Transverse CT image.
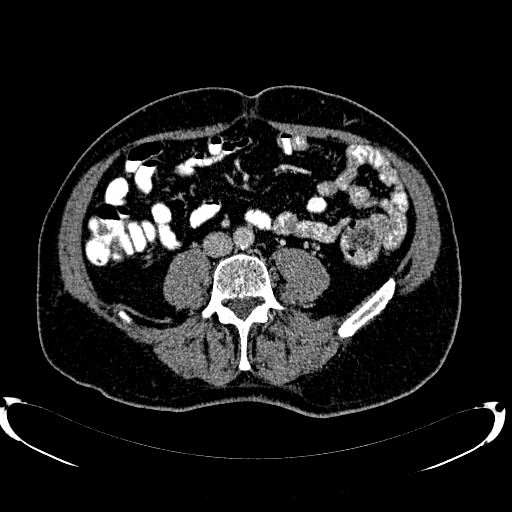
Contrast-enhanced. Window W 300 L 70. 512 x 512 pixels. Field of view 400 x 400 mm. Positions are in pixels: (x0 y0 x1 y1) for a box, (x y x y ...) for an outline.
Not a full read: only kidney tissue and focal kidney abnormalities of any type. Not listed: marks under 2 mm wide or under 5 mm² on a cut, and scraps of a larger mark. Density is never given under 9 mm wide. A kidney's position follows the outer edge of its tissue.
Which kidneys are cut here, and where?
The slice lies below the level of the kidneys, by less than 3 cm; no kidney tissue is cut.
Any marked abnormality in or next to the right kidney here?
No.
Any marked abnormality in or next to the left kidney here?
No.